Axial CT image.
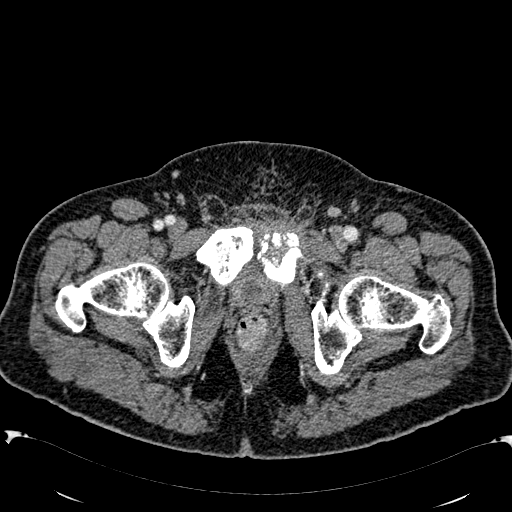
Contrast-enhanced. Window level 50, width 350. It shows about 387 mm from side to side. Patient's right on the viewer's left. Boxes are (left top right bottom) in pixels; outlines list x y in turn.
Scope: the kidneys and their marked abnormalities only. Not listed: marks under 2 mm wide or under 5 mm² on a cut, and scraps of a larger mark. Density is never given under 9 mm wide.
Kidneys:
No kidney is on this slice, which lies about 20 cm below the level of the kidneys.